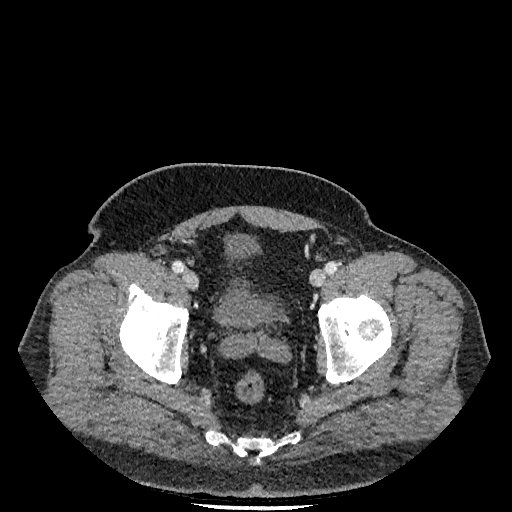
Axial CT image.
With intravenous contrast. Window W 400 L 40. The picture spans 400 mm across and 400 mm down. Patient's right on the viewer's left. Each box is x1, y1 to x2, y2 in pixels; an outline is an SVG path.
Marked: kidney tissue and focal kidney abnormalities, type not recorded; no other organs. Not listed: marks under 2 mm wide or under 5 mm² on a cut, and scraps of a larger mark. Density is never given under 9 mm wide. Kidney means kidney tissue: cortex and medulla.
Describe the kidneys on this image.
The slice lies below the level of the kidney, by about 13 cm; no kidney tissue is cut.